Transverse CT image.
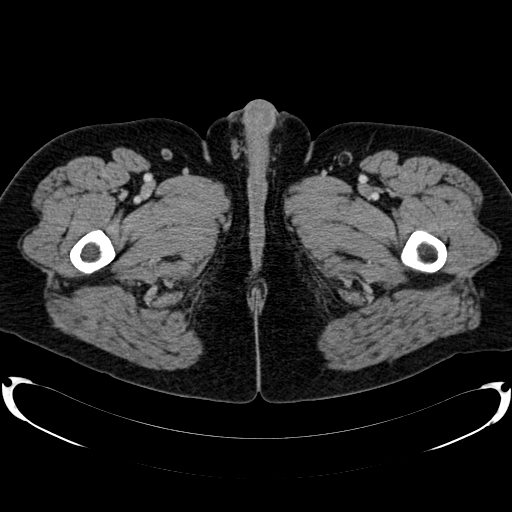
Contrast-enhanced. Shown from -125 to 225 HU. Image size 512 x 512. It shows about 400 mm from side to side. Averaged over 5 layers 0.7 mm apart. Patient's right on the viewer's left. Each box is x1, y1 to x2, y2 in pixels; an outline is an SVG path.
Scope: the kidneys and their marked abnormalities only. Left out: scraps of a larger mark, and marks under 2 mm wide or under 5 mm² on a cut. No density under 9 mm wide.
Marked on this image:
No kidney is on this slice, which lies about 27 cm below the level of the kidneys.